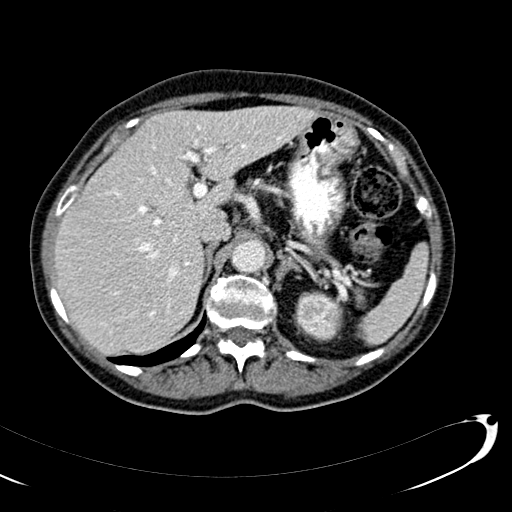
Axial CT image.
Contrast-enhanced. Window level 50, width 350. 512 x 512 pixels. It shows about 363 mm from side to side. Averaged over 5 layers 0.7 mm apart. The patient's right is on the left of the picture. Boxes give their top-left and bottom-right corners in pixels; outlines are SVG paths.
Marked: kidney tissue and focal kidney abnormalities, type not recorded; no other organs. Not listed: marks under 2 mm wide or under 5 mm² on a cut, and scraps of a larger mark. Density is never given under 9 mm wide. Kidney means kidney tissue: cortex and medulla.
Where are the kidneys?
The right kidney is not seen on this cut. Left kidney tissue: outline M306 293H323L328 298L333 300L337 305H339L341 309L340 323L339 326L336 328L335 334L332 338L316 339L303 329L302 325L298 322L296 312L298 311L299 299Z, at the level of its upper pole.
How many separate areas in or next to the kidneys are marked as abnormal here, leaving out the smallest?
None.
No abnormality is recorded in the left kidney on this cut.